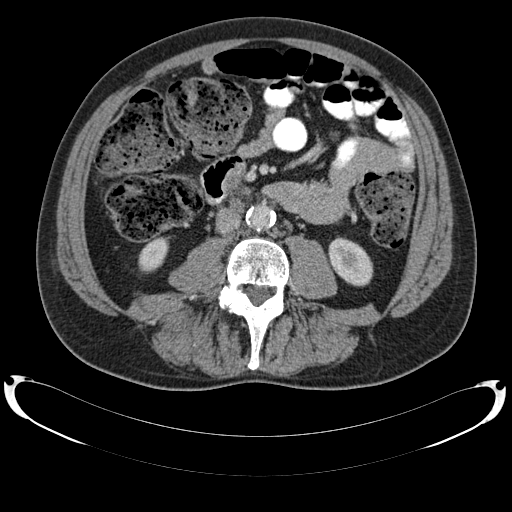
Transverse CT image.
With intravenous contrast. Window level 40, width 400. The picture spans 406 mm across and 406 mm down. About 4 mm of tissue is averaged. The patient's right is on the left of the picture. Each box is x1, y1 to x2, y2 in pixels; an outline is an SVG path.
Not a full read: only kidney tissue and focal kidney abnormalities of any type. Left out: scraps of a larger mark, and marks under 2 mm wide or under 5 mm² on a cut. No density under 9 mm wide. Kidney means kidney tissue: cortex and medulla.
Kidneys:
The right renal parenchyma is at x1=138 y1=236 x2=170 y2=274, at the level of its lower pole. Left kidney tissue: x1=328 y1=237 x2=374 y2=288, at the level of its lower pole.
No focal abnormality is marked in either kidney on this image.